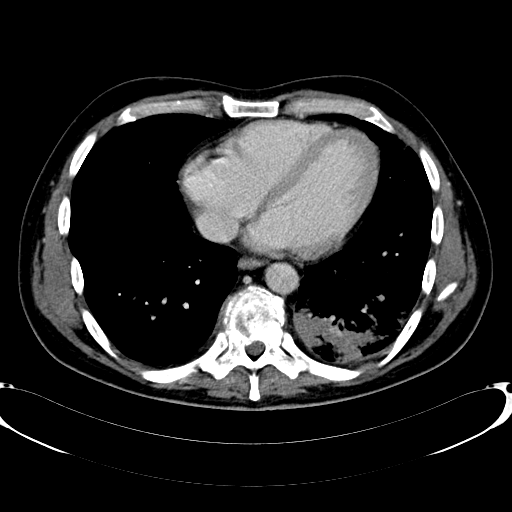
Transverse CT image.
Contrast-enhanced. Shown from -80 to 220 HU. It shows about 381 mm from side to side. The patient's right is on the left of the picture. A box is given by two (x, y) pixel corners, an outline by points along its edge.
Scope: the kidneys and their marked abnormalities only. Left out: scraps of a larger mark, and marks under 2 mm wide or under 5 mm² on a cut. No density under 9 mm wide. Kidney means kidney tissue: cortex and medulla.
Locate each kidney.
This slice is roughly 7 cm above the level of the kidneys and shows no kidney.
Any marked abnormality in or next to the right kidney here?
No.
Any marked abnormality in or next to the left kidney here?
No.